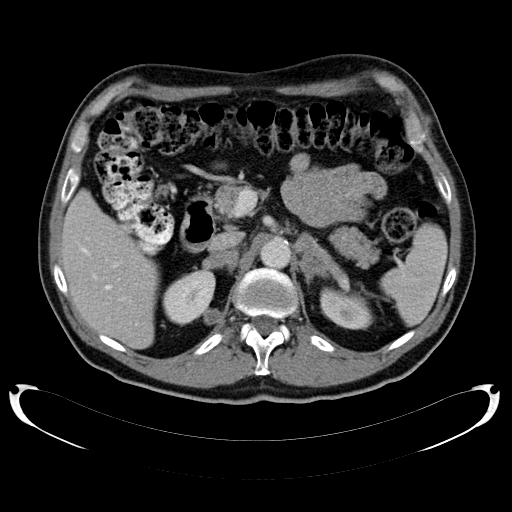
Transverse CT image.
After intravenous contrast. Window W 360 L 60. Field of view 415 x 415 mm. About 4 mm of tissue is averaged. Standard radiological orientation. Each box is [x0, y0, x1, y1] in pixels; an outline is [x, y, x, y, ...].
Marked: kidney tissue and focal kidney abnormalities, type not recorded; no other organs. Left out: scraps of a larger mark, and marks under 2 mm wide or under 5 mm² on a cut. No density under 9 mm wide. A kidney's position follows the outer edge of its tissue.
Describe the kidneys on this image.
Right kidney [161, 270, 217, 324], at the level of its upper third. The left renal parenchyma is at [319, 288, 372, 331], at the level of its upper third.
No focal abnormality is marked in either kidney on this image.